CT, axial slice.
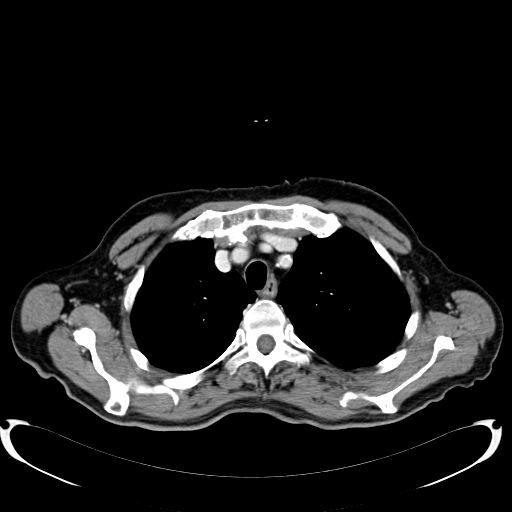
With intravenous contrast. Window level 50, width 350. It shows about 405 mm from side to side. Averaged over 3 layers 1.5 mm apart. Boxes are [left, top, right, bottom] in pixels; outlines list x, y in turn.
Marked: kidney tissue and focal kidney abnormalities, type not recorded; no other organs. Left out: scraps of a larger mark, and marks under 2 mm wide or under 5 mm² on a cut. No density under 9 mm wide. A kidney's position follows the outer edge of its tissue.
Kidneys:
The slice lies above the level of the kidney, by about 24 cm; no kidney tissue is cut.